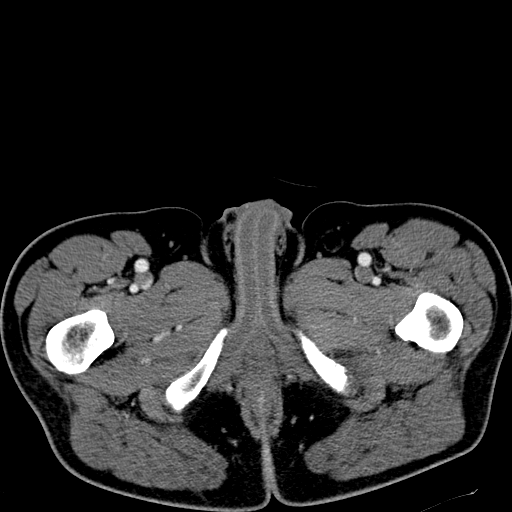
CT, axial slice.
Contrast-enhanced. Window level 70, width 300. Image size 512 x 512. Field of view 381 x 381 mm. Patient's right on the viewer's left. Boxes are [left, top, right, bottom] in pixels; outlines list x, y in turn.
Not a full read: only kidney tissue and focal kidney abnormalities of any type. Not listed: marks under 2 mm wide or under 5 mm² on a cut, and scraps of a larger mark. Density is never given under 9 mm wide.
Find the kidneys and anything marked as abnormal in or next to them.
The slice lies below the level of the kidneys, by roughly 27 cm; no kidney tissue is cut.